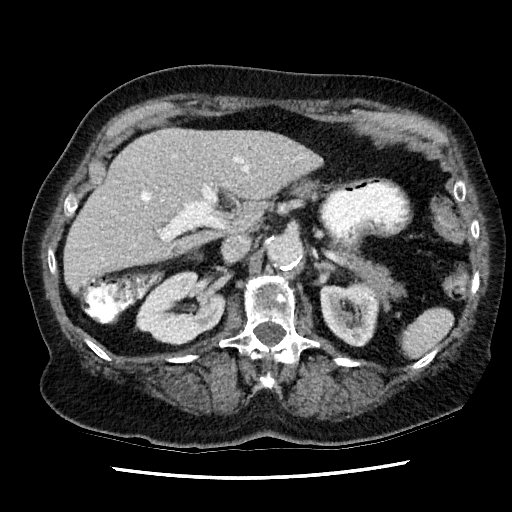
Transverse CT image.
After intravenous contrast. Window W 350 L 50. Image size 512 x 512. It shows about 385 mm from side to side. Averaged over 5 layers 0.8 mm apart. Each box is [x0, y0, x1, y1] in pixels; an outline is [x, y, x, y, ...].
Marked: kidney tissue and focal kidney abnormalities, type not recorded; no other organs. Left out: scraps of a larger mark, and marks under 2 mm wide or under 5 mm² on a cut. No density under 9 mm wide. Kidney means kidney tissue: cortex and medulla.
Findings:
Right kidney tissue: [135, 271, 227, 346], at the level of its mid portion. The left renal parenchyma is at [319, 282, 380, 349], at the level of its upper pole.
No focal lesion is recorded in either kidney on this cut.